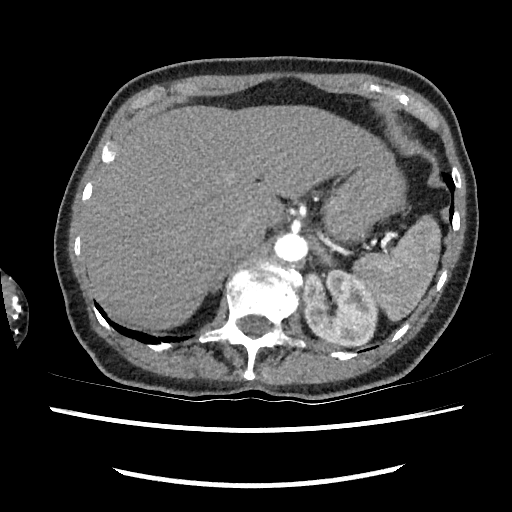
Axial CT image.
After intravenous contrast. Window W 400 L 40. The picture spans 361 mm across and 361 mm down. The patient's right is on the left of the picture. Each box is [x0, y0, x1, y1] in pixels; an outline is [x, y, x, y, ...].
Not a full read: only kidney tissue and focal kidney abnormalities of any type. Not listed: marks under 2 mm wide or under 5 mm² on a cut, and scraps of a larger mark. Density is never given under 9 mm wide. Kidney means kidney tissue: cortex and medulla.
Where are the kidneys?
No right kidney on this image. Left kidney tissue: [302, 268, 379, 348].
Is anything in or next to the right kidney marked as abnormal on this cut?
No.
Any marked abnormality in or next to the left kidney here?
No. No abnormality is recorded in the left kidney on this cut.